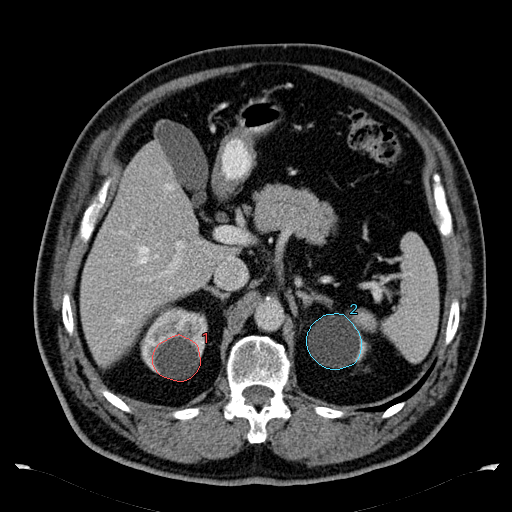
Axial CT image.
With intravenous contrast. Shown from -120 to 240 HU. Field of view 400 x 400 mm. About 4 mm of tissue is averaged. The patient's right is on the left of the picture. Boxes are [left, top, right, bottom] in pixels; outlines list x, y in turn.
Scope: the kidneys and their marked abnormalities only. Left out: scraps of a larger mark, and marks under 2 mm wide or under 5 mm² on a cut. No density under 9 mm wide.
Right kidney tissue: outline [176, 309, 203, 315, 206, 322, 205, 346, 201, 356, 198, 357, 196, 346, 188, 340, 179, 336, 173, 338, 160, 345, 154, 356, 154, 364, 160, 374, 159, 375, 150, 368, 143, 359, 142, 341, 149, 327, 159, 315, 168, 310]; the slice crosses its upper pole. Left kidney [353, 330, 369, 364], at the level of its upper pole.
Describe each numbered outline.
1. The right kidney has an abnormality of 3.6 x 3.4 cm, posterior part, attenuation near 5 HU, near water density.
2. Abnormality of the left kidney, 4.3 x 4.0 cm, about 0 HU inside, near water density, darker than the nearby kidney tissue (about 75 HU).